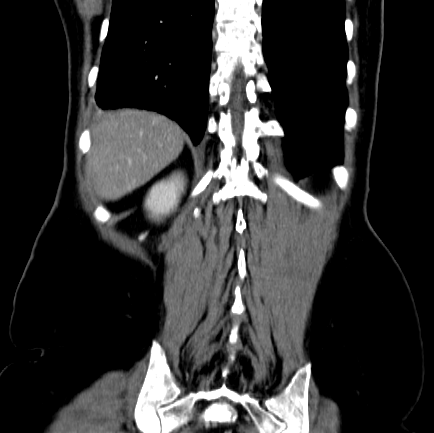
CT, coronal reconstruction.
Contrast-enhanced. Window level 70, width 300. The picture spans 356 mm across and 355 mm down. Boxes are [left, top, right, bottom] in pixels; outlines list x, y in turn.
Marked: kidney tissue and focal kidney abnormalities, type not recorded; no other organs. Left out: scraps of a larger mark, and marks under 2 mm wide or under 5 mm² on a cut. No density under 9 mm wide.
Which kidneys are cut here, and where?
The right renal parenchyma is at [144, 174, 185, 218]. No left kidney on this image.
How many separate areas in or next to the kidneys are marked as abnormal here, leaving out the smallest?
None.
No focal abnormality is marked in the right kidney on this image.